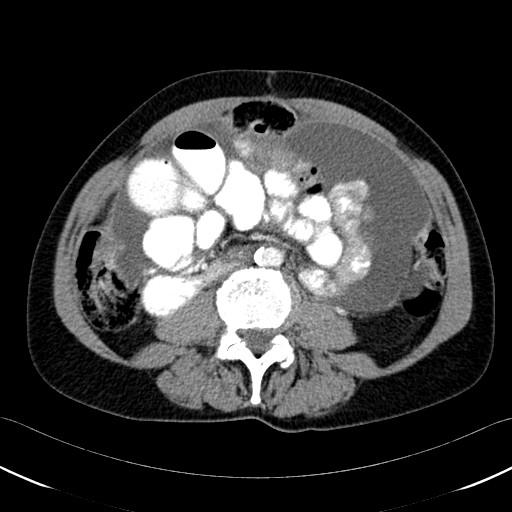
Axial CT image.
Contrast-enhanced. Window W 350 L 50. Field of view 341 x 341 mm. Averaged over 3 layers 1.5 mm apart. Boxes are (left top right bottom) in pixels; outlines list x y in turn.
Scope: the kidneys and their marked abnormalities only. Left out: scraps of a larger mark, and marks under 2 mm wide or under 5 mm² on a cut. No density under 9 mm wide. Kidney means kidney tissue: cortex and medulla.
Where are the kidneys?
The slice lies below the level of the kidneys, by less than 3 cm; no kidney tissue is cut.
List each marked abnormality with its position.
None.